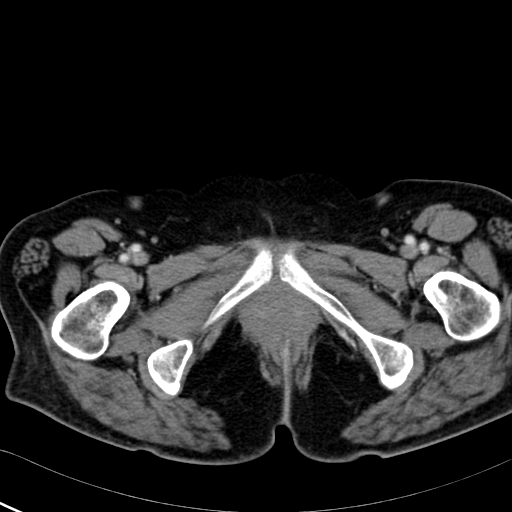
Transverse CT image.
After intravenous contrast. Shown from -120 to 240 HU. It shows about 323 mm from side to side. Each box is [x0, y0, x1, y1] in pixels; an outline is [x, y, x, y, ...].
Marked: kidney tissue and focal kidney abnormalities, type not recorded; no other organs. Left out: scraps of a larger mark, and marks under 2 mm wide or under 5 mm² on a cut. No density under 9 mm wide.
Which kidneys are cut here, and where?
The slice lies below the level of the kidneys, by about 20 cm; no kidney tissue is cut.
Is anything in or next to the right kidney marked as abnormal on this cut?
No.
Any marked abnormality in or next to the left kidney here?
No.